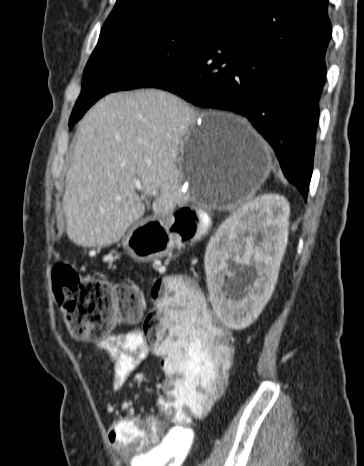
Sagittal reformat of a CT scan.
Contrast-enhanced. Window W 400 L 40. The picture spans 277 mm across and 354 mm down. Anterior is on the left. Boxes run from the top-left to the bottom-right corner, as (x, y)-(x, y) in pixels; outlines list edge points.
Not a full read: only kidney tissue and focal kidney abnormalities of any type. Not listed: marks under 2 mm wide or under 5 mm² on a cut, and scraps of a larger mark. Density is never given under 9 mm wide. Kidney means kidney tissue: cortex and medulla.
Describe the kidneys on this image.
Right kidney (203, 191)-(292, 332).
No abnormality is recorded in the right kidney on this cut.